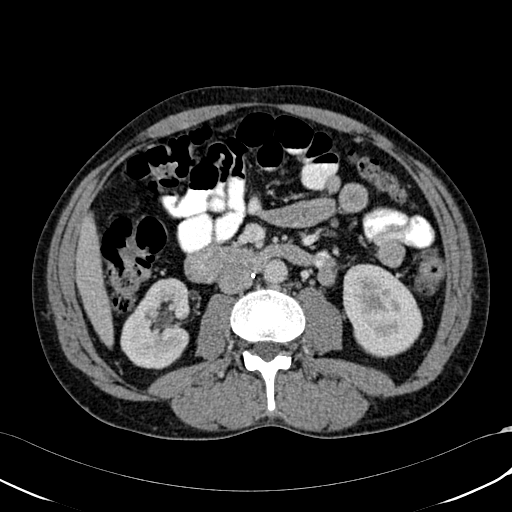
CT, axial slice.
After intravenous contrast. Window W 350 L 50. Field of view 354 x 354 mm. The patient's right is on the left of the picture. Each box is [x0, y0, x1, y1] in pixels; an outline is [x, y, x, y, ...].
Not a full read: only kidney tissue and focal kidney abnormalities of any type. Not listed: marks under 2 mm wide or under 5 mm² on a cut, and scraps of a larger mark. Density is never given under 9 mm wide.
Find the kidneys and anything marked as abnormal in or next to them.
Right kidney tissue: [118, 277, 191, 370]. Left kidney tissue: [341, 262, 423, 358], cut through its lower third.
[{"finding": "focal lesion", "kidney": "right", "size": "6 by 4 mm", "location": "[144, 312, 153, 321]"}]
No focal abnormality is marked in the left kidney on this image.